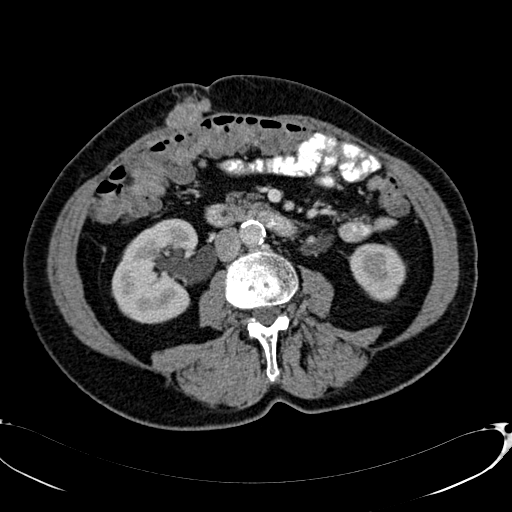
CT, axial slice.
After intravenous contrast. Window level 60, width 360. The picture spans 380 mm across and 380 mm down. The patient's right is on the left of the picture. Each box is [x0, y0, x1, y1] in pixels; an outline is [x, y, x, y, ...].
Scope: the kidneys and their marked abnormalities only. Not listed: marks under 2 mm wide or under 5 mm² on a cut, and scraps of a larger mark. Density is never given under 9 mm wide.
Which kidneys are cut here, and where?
The right renal parenchyma is at [110, 217, 199, 325]. Left kidney tissue: [348, 242, 407, 303], at the level of its lower third.
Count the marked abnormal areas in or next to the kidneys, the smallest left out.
None.
No abnormality is recorded in either kidney on this cut.